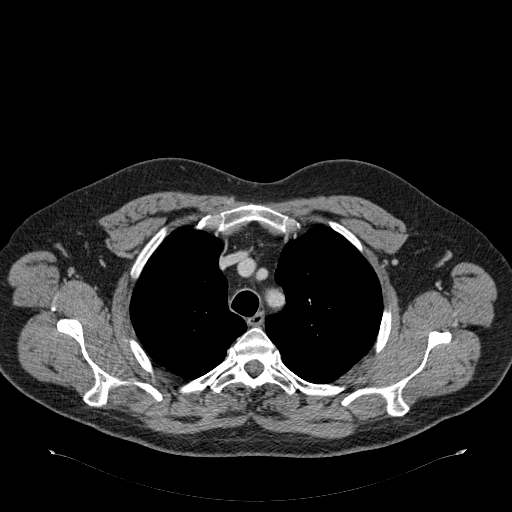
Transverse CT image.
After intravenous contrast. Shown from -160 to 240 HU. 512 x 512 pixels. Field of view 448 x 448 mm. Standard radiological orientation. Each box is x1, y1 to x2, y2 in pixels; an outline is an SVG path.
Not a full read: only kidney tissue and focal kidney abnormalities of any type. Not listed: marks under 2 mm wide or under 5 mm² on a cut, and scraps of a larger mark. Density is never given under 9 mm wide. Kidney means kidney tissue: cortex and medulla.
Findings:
No kidney is on this slice, which lies about 23 cm above the level of the kidneys.